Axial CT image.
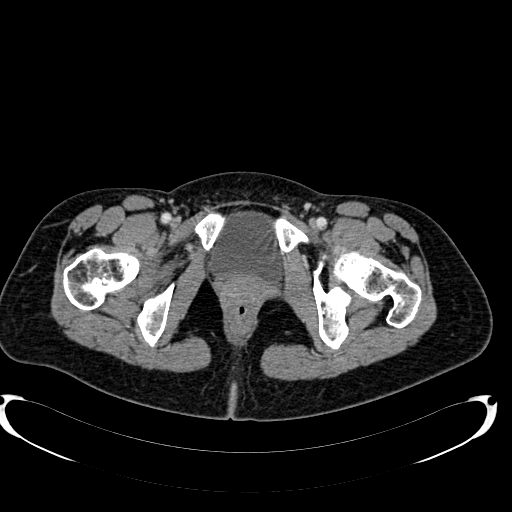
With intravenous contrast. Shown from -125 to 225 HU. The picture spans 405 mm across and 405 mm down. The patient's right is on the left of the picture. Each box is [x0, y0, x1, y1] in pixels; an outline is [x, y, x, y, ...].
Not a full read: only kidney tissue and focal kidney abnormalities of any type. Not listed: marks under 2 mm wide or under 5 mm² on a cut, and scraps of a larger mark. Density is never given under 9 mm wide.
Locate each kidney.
This slice is roughly 20 cm below the level of the kidney and shows no kidney.
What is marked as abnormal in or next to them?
None.